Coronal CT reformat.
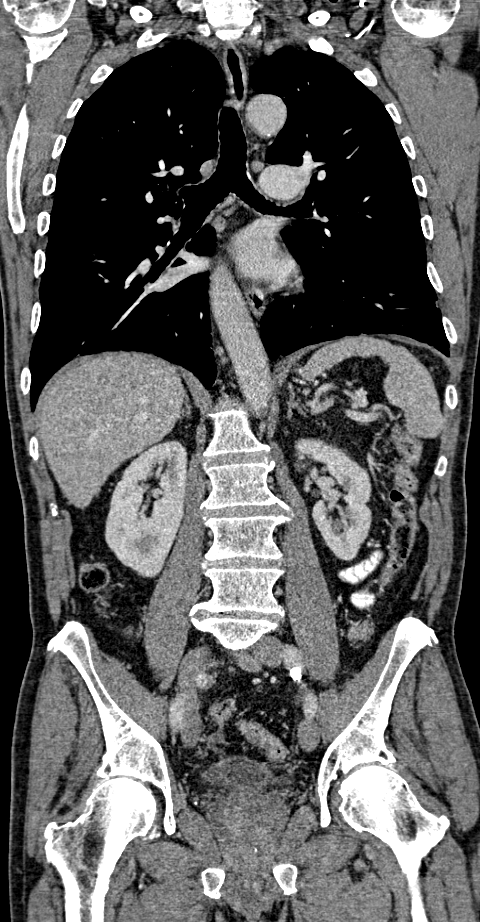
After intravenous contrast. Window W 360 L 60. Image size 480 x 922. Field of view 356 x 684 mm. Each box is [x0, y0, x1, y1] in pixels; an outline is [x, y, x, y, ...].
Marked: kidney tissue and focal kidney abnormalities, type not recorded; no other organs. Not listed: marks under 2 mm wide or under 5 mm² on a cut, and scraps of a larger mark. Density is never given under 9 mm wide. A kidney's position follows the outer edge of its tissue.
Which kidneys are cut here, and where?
Right kidney tissue: outline [172, 441, 181, 444, 188, 454, 187, 483, 184, 498, 185, 514, 162, 569, 155, 576, 146, 576, 135, 572, 123, 563, 111, 550, 106, 539, 106, 519, 109, 514, 109, 508, 111, 505, 113, 493, 120, 479, 120, 476, 139, 456, 150, 448, 157, 444]. Left kidney tissue: outline [302, 439, 312, 439, 318, 441, 334, 451, 346, 454, 362, 467, 370, 477, 371, 484, 373, 487, 372, 499, 368, 505, 371, 512, 371, 525, 368, 529, 368, 533, 365, 540, 352, 561, 343, 561, 334, 553, 322, 537, 321, 532, 313, 519, 312, 511, 314, 505, 317, 502, 323, 501, 328, 508, 330, 516, 335, 521, 343, 525, 350, 524, 350, 521, 345, 517, 348, 511, 346, 507, 348, 504, 342, 499, 345, 488, 336, 480, 322, 462, 315, 461, 310, 457, 306, 457, 297, 450, 298, 443].
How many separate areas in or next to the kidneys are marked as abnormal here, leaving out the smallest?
None.
No focal lesion is recorded in either kidney on this cut.